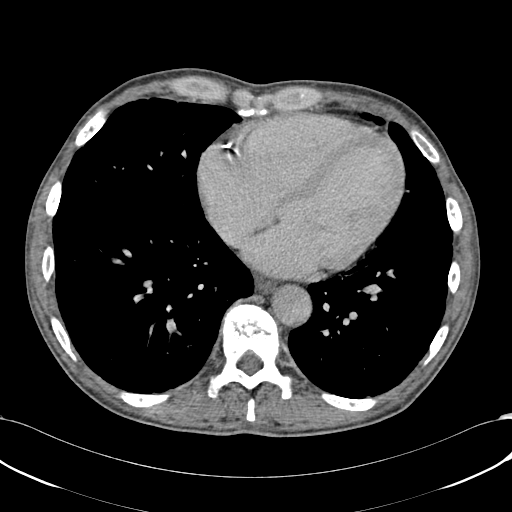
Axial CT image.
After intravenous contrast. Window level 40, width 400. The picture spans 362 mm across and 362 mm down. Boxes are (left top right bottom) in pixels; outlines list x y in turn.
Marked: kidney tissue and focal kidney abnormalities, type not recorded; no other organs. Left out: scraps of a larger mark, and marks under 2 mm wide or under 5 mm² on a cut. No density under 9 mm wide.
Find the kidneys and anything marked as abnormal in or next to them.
This slice is about 8 cm above the level of the kidneys and shows no kidney.